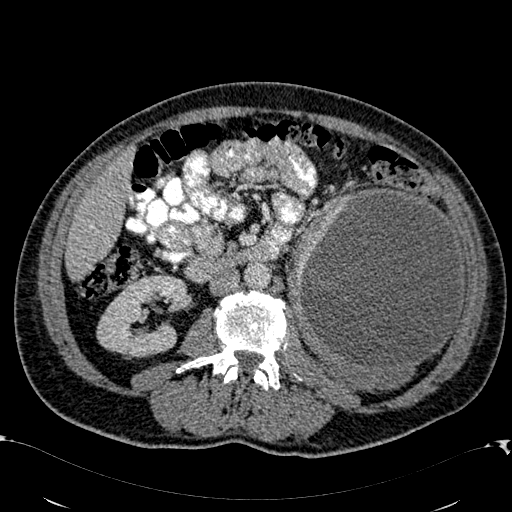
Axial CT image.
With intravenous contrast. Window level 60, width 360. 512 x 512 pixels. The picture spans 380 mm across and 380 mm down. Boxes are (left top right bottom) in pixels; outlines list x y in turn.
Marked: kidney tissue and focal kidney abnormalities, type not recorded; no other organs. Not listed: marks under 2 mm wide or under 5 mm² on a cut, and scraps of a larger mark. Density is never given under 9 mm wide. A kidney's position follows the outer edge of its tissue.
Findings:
The right renal parenchyma is at (94 274 187 357), cut through its mid portion. Left kidney tissue: in two parts, outline (343 194 352 195 349 201 341 208 339 214 331 223 322 239 306 262 301 279 301 297 303 306 311 324 322 341 338 356 365 370 394 371 411 369 402 381 396 387 393 388 365 389 333 372 324 364 304 339 295 322 291 310 290 274 301 240 312 225 322 207 329 201) and (356 185 411 195).
Right renal focal abnormality, at (124 352 131 359); under 5 mm on this cut. 13.7 x 12.5 cm focal abnormality of the left kidney, outline (365 190 398 191 412 193 422 197 435 205 446 215 447 219 451 223 456 235 459 238 462 255 466 263 463 300 461 303 460 313 458 315 451 337 436 355 431 356 420 365 409 370 364 370 337 356 322 342 311 325 303 307 301 298 301 278 306 261 322 238 331 222 339 213 341 207 349 200 353 194); attenuation near 15 HU, lower than the kidney tissue beside it (about 55 HU).
Summary: two marked focal abnormalities.